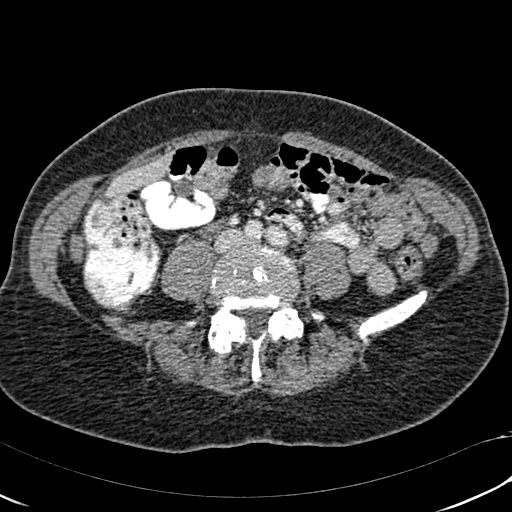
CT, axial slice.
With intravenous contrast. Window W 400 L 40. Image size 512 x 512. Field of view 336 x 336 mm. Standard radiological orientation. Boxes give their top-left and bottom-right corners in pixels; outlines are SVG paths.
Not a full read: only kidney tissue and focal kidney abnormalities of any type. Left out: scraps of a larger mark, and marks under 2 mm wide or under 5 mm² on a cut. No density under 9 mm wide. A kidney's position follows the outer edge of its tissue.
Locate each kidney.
The slice lies below the level of the kidneys, by less than 3 cm; no kidney tissue is cut.
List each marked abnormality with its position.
None.